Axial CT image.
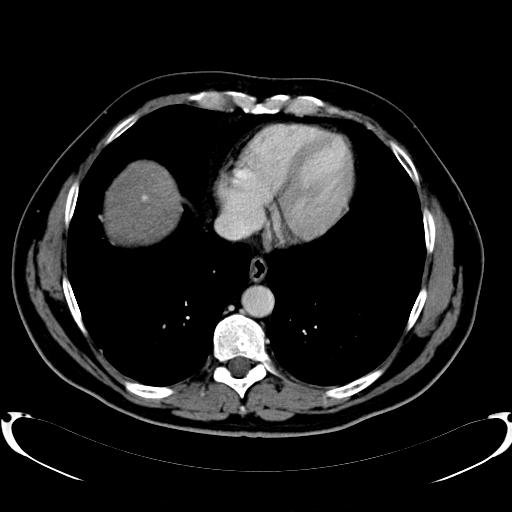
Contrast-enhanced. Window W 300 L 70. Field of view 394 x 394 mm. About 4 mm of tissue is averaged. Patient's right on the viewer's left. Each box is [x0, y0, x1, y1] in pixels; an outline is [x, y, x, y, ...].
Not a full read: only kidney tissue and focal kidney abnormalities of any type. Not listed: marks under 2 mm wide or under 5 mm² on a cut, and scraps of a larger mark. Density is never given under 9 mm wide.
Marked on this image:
This slice is roughly 7 cm above the level of the kidneys and shows no kidney.